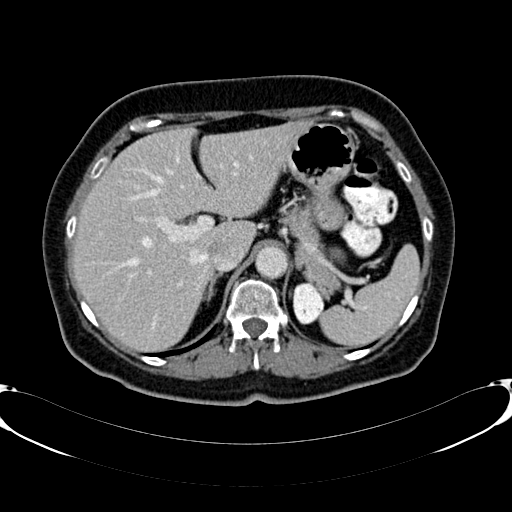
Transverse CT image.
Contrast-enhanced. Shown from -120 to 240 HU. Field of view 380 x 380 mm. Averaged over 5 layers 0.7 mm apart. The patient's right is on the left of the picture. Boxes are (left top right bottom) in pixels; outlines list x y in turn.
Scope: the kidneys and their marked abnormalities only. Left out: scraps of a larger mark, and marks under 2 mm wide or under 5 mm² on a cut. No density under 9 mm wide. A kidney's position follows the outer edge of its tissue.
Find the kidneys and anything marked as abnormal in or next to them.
No kidney is on this slice, which lies less than 3 cm above the level of the kidney.